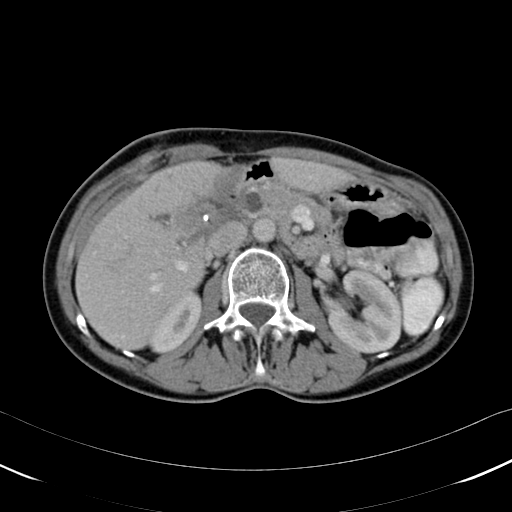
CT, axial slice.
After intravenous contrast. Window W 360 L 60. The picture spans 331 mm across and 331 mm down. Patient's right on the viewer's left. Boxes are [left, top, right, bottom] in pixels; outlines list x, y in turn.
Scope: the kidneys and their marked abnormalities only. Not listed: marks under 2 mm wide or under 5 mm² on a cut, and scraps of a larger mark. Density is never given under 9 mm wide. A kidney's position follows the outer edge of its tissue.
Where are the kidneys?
Right kidney [150, 290, 203, 355]; the slice crosses its upper third. Left kidney [320, 269, 403, 354], cut through its middle third.
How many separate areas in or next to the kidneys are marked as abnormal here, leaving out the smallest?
None.
No focal abnormality is recorded in either kidney on this cut.